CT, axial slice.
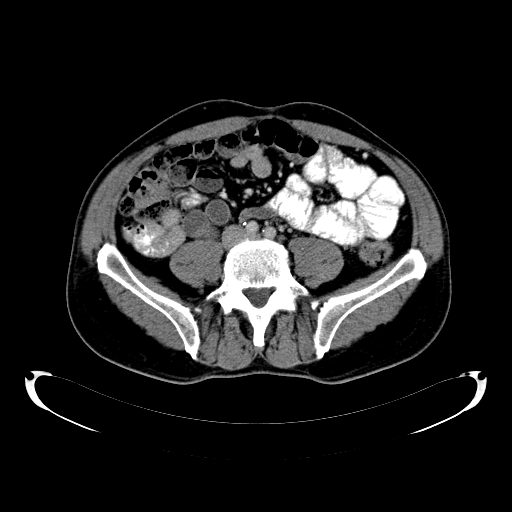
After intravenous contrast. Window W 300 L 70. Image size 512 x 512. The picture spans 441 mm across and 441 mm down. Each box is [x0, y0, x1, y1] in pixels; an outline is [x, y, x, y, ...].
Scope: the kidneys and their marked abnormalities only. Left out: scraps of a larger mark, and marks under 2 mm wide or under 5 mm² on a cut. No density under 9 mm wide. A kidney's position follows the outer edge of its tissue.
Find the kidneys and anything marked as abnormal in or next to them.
This slice is roughly 3 cm below the level of the kidneys and shows no kidney.